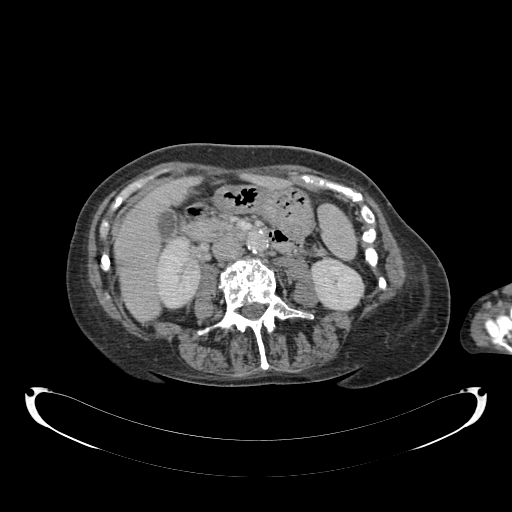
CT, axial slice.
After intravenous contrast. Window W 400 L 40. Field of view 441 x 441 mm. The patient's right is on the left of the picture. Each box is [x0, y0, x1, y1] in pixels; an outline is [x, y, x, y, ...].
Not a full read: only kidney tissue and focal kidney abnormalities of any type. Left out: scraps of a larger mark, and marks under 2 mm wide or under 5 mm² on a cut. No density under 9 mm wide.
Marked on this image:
The right renal parenchyma is at [154, 234, 203, 311]. The left renal parenchyma is at [309, 256, 367, 313], cut through its lower pole.
No focal abnormality is recorded in either kidney on this cut.